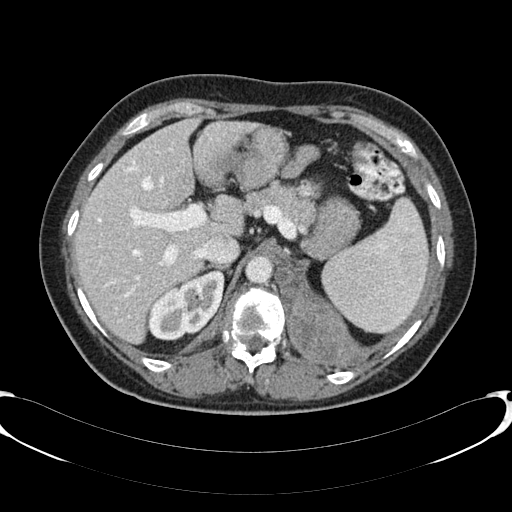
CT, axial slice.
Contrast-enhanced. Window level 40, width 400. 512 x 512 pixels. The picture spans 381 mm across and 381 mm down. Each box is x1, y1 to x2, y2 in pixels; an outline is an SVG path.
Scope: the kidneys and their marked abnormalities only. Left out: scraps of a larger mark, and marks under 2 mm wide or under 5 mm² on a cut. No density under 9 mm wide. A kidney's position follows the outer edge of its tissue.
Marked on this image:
Right kidney x1=147 y1=269 x2=226 y2=342, at the level of its upper pole. The left kidney is not seen on this cut.
No abnormality is recorded in the right kidney on this cut.